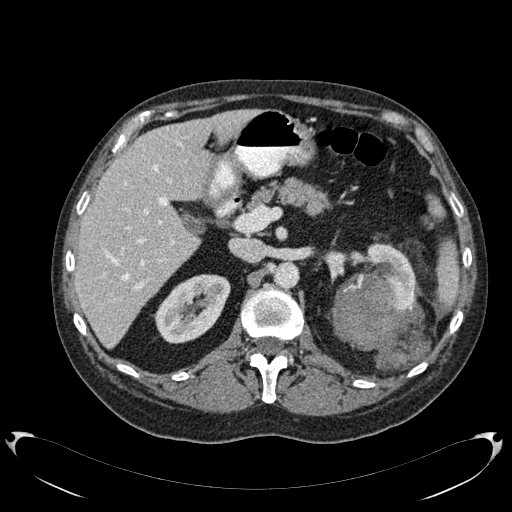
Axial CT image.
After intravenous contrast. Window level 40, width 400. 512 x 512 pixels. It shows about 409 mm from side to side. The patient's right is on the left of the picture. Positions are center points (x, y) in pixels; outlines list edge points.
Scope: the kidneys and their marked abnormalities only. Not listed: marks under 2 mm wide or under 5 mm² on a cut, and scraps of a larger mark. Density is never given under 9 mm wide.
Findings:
Right kidney tissue: outline (199, 275) (217, 275) (218, 277) (227, 279) (231, 287) (227, 302) (225, 303) (222, 313) (220, 314) (217, 322) (207, 332) (187, 342) (169, 343) (159, 332) (155, 318) (156, 312) (158, 311) (161, 303) (168, 297) (168, 295) (173, 291) (174, 288) (176, 288) (179, 284) (186, 282) (189, 279) (198, 277). Left kidney tissue: outline (378, 243) (396, 248) (407, 258) (412, 267) (414, 272) (415, 283) (416, 283) (417, 281) (417, 303) (413, 305) (412, 310) (399, 309) (396, 294) (387, 280) (381, 275) (375, 273) (367, 273) (363, 283) (356, 284) (357, 279) (355, 276) (361, 275) (366, 268) (365, 259) (368, 247).
| Finding and side | Description | Size on this cut | Attenuation | Position |
|---|---|---|---|---|
| lesion, left kidney | - | 86 x 60 mm | about 40 HU inside, lower than the kidney tissue beside it (about 115 HU) | outline (366, 273) (376, 273) (384, 276) (387, 279) (396, 293) (397, 302) (400, 309) (411, 310) (413, 308) (413, 304) (419, 304) (423, 332) (430, 339) (430, 346) (427, 353) (423, 357) (415, 361) (414, 361) (417, 362) (411, 366) (410, 368) (379, 369) (376, 364) (376, 349) (363, 349) (361, 347) (354, 347) (341, 336) (335, 327) (335, 302) (340, 289) (352, 277) (357, 278) (357, 284) (361, 284) (365, 278) |
No focal abnormality is marked in the right kidney on this image.